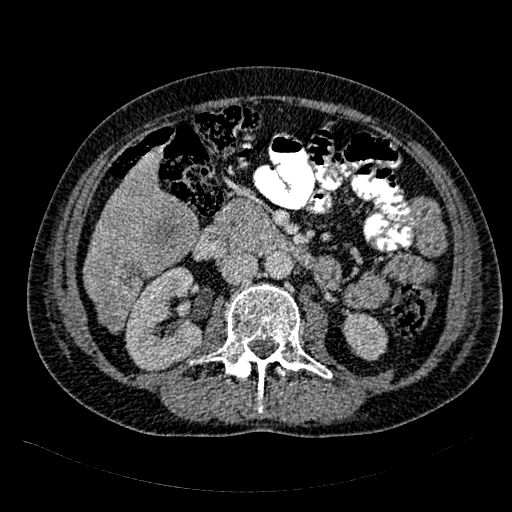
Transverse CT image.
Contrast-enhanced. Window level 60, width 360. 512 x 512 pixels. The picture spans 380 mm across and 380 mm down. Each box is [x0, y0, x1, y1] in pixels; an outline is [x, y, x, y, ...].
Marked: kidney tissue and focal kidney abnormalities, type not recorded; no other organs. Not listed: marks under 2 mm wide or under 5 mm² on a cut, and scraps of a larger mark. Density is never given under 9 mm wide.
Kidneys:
The right renal parenchyma is at [124, 266, 204, 373], at the level of its interpolar region. Left kidney tissue: [342, 313, 391, 363], at the level of its lower pole.
No focal abnormality is marked in either kidney on this image.